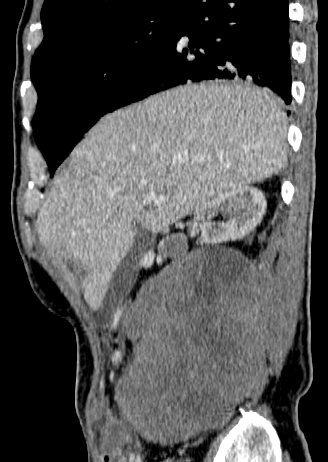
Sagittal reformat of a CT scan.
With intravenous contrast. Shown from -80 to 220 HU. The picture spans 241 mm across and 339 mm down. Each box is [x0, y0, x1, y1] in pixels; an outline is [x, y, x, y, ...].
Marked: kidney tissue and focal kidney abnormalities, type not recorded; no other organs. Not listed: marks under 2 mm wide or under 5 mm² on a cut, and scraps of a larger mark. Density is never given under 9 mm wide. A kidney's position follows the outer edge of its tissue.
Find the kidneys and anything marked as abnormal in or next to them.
Right kidney tissue: outline [245, 185, 249, 185, 259, 190, 267, 202, 266, 212, 261, 218, 260, 224, 257, 226, 256, 231, 244, 239, 238, 239, 237, 241, 222, 241, 221, 245, 208, 245, 206, 243, 203, 243, 201, 235, 203, 232, 204, 225, 214, 225, 216, 223, 219, 223, 223, 217, 222, 214, 219, 212, 217, 213, 210, 221, 206, 220, 206, 217, 196, 216, 196, 213, 199, 211, 199, 206, 201, 204, 204, 204, 217, 198, 230, 190, 231, 188, 236, 188, 238, 186].
No lesion is recorded in the right kidney on this cut.